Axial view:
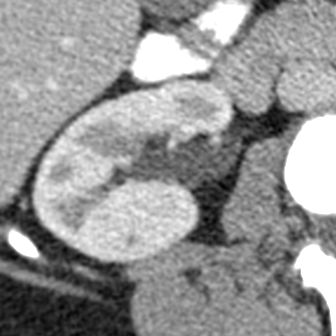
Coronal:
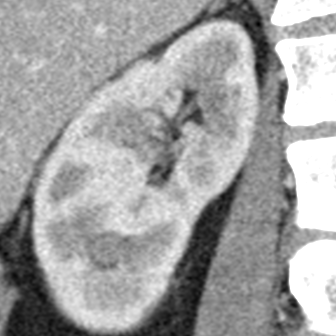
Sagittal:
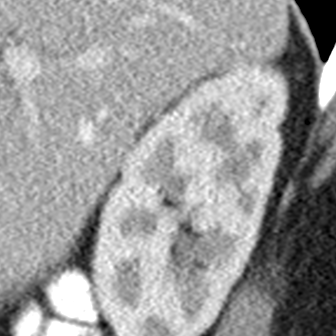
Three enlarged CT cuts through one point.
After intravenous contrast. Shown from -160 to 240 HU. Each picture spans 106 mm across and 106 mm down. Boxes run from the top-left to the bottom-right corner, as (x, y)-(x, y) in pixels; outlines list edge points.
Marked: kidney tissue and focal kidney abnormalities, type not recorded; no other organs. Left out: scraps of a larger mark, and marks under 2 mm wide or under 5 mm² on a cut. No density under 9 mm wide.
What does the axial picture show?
Right kidney (31, 78)-(234, 264), cut through its middle third.
No abnormality is recorded in the right kidney on this cut.
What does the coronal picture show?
Right kidney (30, 18)-(261, 335).
The right kidney shows no marked abnormality here.
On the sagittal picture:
Right kidney tissue: (91, 64)-(291, 335).
The right kidney shows no marked abnormality here.